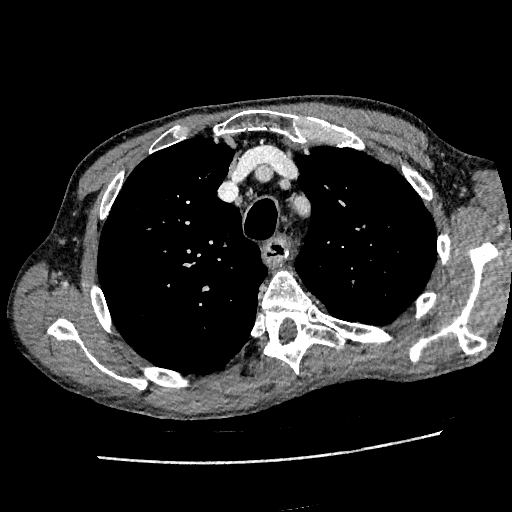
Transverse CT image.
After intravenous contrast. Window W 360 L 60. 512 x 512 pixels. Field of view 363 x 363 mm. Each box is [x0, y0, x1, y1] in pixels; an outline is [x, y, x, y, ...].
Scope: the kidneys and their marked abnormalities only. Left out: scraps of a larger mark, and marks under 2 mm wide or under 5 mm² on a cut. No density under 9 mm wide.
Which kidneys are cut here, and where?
The slice lies above the level of the kidneys, by about 16 cm; no kidney tissue is cut.
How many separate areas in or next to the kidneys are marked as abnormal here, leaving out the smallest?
None.